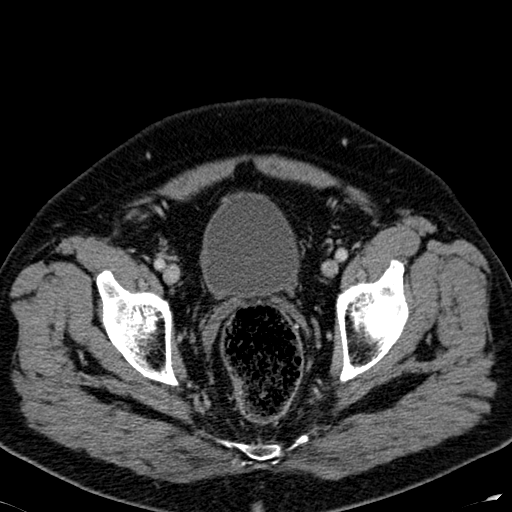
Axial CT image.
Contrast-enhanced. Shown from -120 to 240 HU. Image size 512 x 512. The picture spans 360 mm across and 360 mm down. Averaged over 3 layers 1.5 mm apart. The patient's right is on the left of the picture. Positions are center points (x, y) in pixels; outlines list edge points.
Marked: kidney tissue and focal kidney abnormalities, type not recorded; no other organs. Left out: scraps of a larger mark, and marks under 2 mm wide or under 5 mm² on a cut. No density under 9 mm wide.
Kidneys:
The slice lies below the level of the kidneys, by about 16 cm; no kidney tissue is cut.